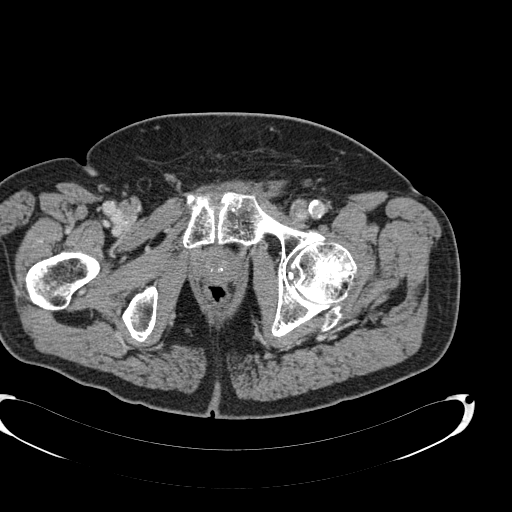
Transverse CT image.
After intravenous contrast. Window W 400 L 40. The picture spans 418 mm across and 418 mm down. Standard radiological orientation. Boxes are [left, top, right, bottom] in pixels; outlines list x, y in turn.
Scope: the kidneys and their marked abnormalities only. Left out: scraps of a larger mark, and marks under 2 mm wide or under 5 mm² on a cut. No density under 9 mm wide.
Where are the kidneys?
No kidney is on this slice, which lies about 17 cm below the level of the kidneys.
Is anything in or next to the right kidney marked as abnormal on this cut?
No.
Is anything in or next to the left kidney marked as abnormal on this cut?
No.